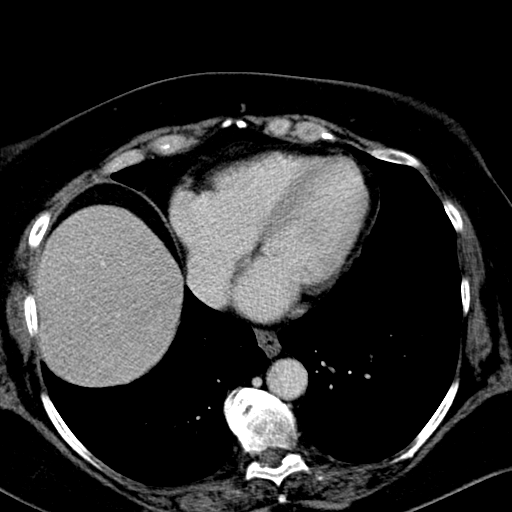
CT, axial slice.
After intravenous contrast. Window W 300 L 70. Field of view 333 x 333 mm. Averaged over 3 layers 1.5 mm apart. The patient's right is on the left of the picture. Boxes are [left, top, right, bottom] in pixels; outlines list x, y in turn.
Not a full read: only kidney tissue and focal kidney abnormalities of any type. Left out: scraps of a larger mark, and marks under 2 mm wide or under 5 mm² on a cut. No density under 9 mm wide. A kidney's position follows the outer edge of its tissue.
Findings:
The slice lies above the level of the kidneys, by about 8 cm; no kidney tissue is cut.